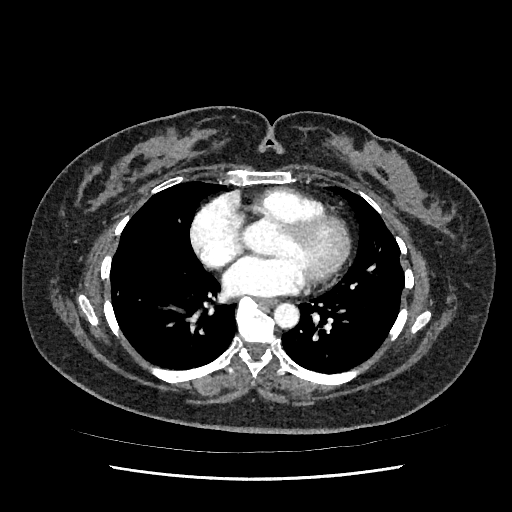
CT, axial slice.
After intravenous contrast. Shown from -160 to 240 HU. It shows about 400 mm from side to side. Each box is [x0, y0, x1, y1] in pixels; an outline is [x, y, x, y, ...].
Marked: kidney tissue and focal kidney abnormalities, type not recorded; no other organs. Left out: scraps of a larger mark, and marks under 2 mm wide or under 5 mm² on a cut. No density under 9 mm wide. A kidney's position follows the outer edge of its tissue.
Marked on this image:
The slice lies above the level of the kidneys, by about 10 cm; no kidney tissue is cut.